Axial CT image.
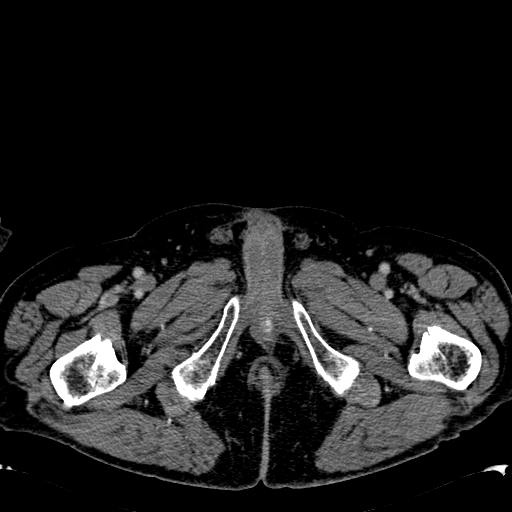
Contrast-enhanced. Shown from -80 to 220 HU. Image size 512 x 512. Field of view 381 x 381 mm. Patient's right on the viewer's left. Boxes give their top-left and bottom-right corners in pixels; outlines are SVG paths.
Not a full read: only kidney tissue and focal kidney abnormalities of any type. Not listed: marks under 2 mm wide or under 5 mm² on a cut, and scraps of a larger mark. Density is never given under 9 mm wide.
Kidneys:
The slice lies below the level of the kidneys, by roughly 25 cm; no kidney tissue is cut.